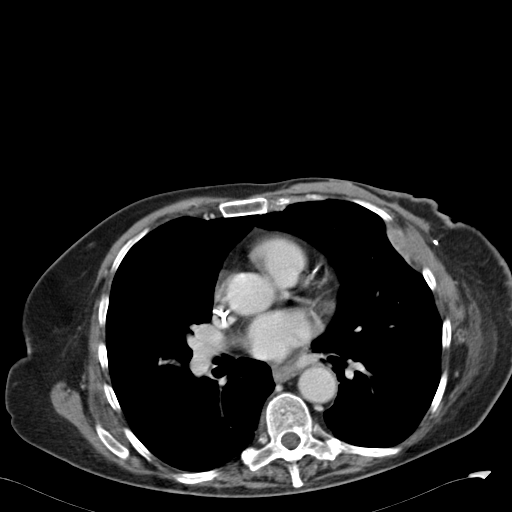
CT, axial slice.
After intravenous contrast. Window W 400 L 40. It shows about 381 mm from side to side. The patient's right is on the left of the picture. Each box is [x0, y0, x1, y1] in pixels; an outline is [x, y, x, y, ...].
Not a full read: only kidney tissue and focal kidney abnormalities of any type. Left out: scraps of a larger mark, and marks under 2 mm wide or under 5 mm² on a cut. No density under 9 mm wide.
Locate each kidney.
This slice is roughly 9 cm above the level of the kidneys and shows no kidney.
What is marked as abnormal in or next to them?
None.